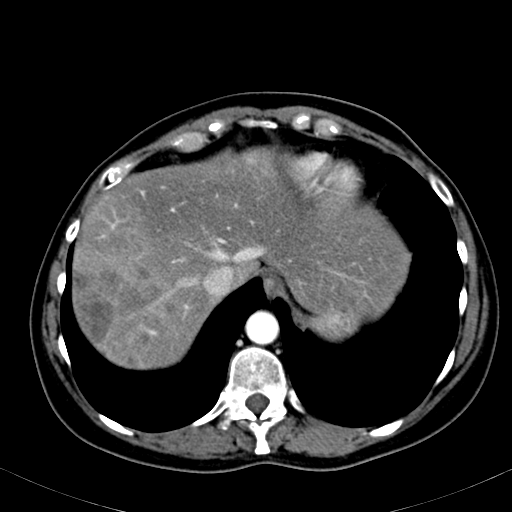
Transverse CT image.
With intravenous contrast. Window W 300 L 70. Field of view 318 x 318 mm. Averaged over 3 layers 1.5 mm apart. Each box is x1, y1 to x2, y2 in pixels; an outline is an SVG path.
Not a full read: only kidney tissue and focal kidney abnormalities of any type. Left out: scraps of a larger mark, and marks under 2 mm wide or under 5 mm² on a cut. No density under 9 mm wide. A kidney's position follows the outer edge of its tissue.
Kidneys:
The slice lies above the level of the kidneys, by about 4 cm; no kidney tissue is cut.